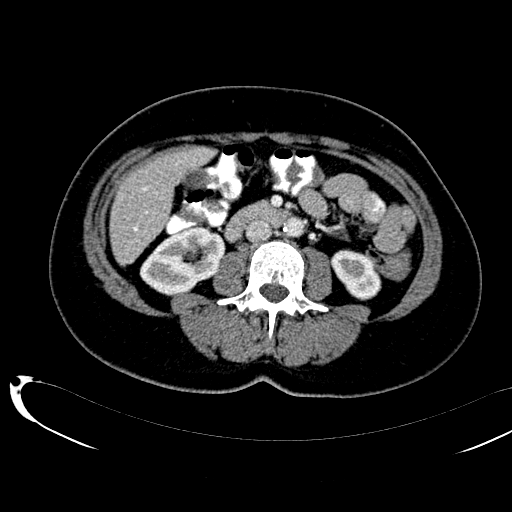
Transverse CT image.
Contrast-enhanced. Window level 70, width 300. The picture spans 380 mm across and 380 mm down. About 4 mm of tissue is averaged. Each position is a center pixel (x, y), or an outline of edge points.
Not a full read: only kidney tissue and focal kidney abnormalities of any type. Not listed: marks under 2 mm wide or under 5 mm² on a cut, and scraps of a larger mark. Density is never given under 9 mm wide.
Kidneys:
Right kidney tissue: outline (193, 228) (206, 229) (209, 232) (220, 236) (222, 241) (224, 242) (224, 255) (218, 265) (218, 270) (216, 271) (217, 272) (213, 274) (215, 274) (208, 279) (202, 279) (190, 290) (178, 294) (164, 293) (146, 283) (142, 278) (140, 270) (148, 259) (162, 244) (171, 237) (178, 233), at the level of its lower pole. Left kidney tissue: outline (350, 252) (364, 255) (368, 257) (372, 262) (373, 271) (379, 279) (380, 285) (377, 292) (370, 297) (353, 295) (349, 291) (347, 286) (338, 277) (333, 267) (333, 260) (336, 255) (340, 253), at the level of its lower pole.
No focal abnormality is marked in either kidney on this image.